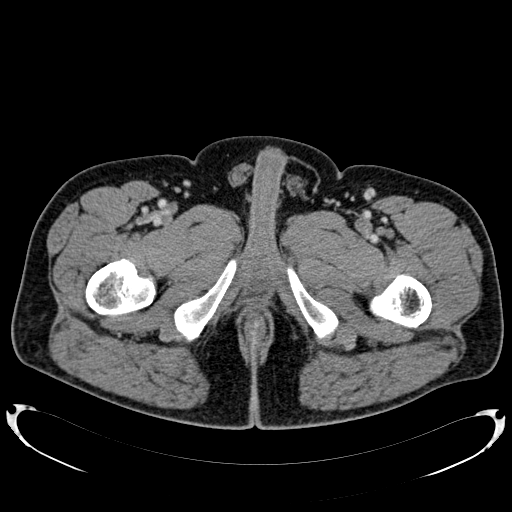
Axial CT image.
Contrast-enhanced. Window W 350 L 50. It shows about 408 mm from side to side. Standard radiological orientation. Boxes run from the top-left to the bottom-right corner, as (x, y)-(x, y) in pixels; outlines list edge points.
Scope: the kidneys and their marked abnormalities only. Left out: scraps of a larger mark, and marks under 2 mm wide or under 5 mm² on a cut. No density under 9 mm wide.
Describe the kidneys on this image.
The slice lies below the level of the kidneys, by about 21 cm; no kidney tissue is cut.